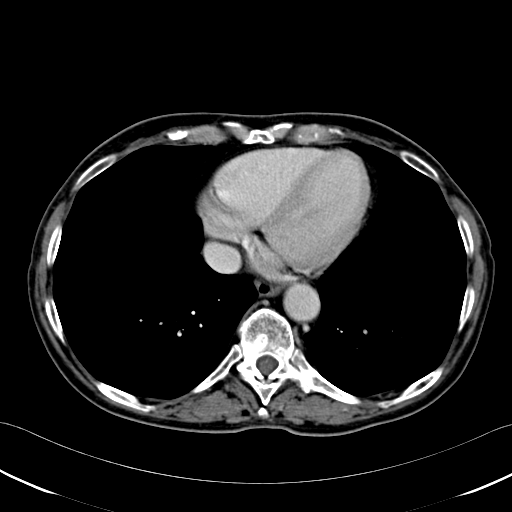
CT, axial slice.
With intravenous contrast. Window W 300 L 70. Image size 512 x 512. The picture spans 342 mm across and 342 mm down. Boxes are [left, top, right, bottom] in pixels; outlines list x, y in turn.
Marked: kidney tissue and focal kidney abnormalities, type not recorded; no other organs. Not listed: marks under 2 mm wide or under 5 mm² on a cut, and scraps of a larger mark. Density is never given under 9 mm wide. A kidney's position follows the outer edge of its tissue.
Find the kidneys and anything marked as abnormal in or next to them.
The slice lies above the level of the kidneys, by roughly 8 cm; no kidney tissue is cut.